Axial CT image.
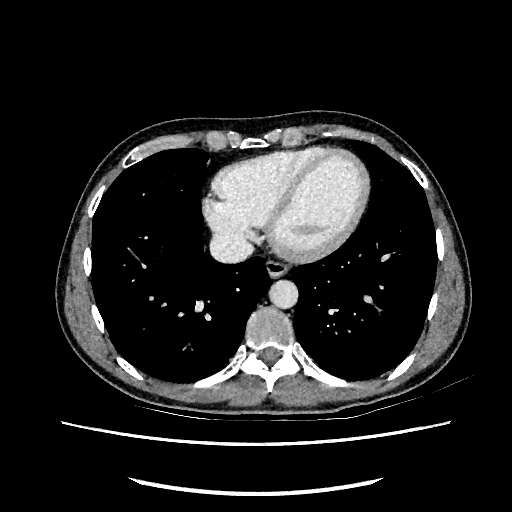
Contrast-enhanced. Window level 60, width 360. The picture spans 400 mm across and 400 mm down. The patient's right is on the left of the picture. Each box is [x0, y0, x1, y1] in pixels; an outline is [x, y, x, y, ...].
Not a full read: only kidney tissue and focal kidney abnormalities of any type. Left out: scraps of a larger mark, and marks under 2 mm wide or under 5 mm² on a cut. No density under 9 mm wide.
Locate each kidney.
This slice is about 8 cm above the level of the kidneys and shows no kidney.
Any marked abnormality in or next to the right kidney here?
No.
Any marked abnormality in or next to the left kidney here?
No.